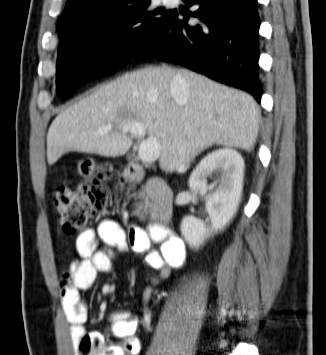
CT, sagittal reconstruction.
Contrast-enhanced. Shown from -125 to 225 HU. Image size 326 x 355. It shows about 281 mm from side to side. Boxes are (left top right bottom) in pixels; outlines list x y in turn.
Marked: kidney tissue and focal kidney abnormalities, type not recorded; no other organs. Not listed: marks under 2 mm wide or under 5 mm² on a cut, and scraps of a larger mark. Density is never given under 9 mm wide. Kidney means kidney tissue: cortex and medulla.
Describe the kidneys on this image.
Right kidney tissue: outline (223 147 228 147 235 150 243 158 244 161 241 205 235 212 231 221 222 230 219 232 215 232 213 235 206 239 205 242 198 248 194 248 188 244 181 233 182 221 189 215 196 215 205 225 207 223 207 209 205 201 195 192 190 190 189 179 193 170 203 158 210 152).